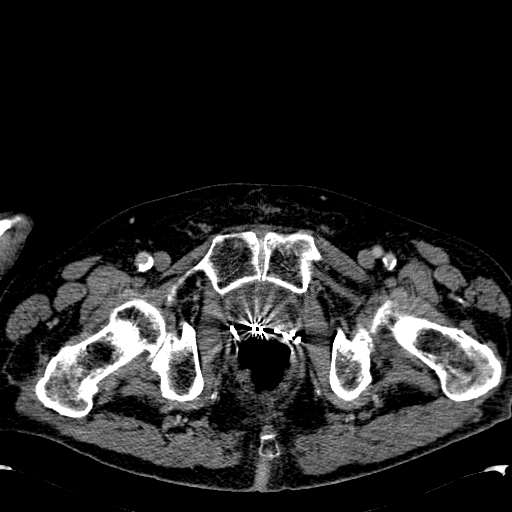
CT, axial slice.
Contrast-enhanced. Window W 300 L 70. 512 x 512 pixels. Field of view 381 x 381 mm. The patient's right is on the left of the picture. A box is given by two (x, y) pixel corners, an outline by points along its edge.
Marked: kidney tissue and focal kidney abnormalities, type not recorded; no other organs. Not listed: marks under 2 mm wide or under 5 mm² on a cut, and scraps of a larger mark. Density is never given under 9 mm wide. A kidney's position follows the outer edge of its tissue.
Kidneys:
No kidney is on this slice, which lies roughly 21 cm below the level of the kidneys.